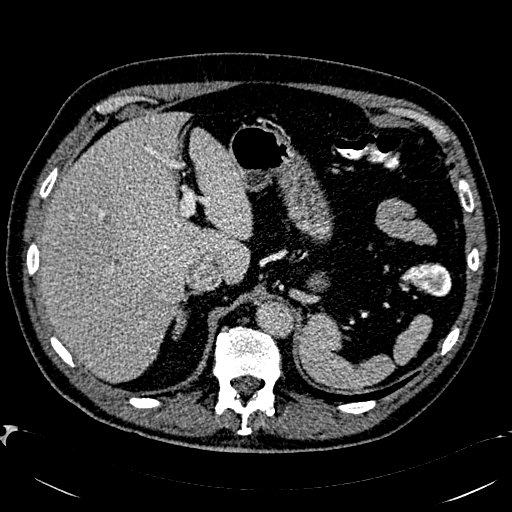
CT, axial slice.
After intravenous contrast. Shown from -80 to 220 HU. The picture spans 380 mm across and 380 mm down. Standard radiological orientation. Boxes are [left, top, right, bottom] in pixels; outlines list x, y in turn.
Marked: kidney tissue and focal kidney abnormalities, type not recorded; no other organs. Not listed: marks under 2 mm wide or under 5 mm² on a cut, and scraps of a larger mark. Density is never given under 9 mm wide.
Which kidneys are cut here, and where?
This slice is less than 3 cm above the level of the kidney and shows no kidney.
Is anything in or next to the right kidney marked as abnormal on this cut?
No.
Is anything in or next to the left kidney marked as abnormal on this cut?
No.